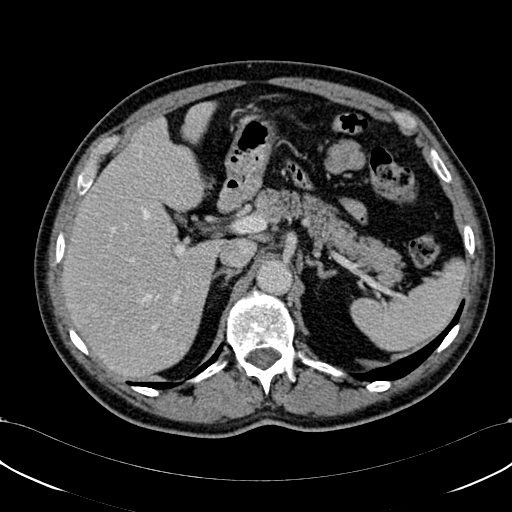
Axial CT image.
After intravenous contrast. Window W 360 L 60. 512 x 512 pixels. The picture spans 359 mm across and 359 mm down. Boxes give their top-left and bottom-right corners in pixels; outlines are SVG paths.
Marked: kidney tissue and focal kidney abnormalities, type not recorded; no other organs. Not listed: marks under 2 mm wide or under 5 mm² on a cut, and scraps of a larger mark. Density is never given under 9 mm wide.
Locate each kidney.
No kidney is on this slice, which lies less than 3 cm above the level of the kidneys.
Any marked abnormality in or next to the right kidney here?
No.
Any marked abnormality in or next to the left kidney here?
No.